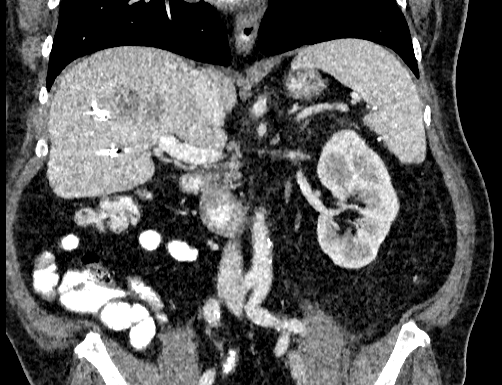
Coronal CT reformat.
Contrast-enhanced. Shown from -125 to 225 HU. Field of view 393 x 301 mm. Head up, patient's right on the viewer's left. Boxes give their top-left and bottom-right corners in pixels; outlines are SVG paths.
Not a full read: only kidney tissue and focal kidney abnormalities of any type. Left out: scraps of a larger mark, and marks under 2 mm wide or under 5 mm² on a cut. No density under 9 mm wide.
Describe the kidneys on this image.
The right kidney is not seen on this cut. Left kidney tissue: x1=316 y1=131 x2=399 y2=270.
No focal abnormality is marked in the left kidney on this image.